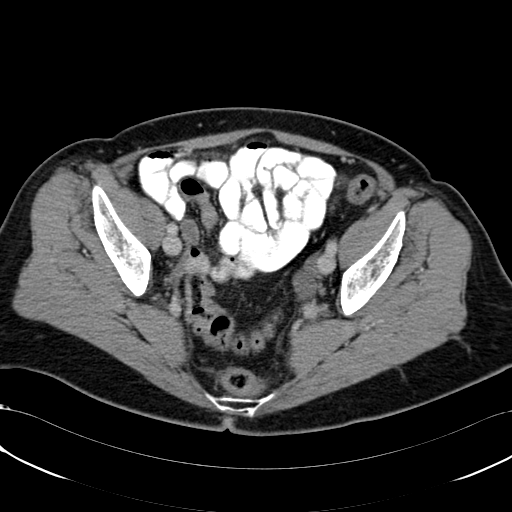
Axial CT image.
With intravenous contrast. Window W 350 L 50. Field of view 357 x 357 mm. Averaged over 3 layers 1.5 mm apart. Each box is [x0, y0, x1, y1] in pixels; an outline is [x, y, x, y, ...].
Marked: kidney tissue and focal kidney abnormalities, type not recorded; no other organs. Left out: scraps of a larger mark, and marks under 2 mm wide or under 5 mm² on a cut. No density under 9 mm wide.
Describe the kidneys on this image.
No kidney is on this slice, which lies roughly 8 cm below the level of the kidneys.